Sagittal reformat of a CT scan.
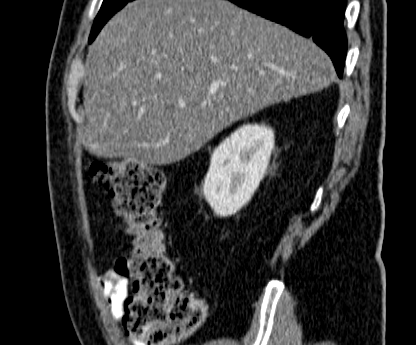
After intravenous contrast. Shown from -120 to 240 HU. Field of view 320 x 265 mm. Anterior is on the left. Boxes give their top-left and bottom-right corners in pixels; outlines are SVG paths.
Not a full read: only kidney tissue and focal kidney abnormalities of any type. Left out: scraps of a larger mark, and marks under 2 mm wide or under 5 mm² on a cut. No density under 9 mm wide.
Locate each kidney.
Right kidney x1=201 y1=121 x2=277 y2=218.
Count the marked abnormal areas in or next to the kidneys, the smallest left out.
None to list on this cut.